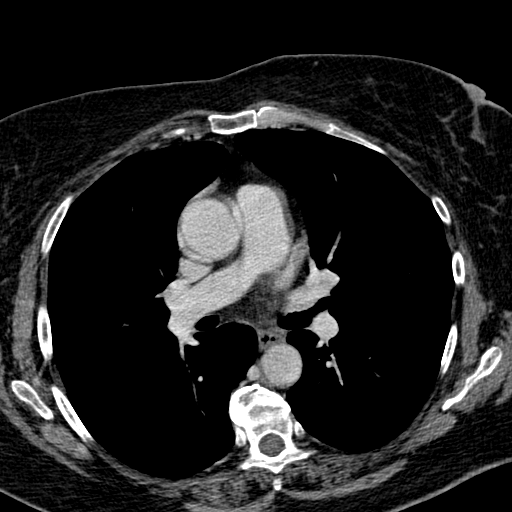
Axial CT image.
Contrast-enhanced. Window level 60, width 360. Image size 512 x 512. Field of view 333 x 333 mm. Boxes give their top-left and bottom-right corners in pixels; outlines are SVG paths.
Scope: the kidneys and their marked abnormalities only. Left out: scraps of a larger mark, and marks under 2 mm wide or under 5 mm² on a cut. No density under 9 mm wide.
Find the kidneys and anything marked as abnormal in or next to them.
The slice lies above the level of the kidneys, by roughly 14 cm; no kidney tissue is cut.